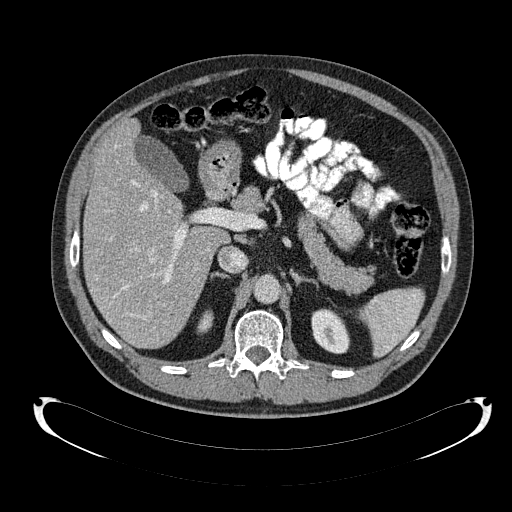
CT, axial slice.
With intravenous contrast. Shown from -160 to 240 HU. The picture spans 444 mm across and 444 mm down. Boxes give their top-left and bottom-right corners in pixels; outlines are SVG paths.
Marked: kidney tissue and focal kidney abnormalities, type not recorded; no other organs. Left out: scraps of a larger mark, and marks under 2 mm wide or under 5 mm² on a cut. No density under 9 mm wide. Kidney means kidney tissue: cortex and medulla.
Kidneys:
Right kidney x1=196 y1=309 x2=216 y2=335, cut through its upper pole. Left kidney x1=310 y1=307 x2=351 y2=355, cut through its upper pole.
No focal abnormality is marked in either kidney on this image.